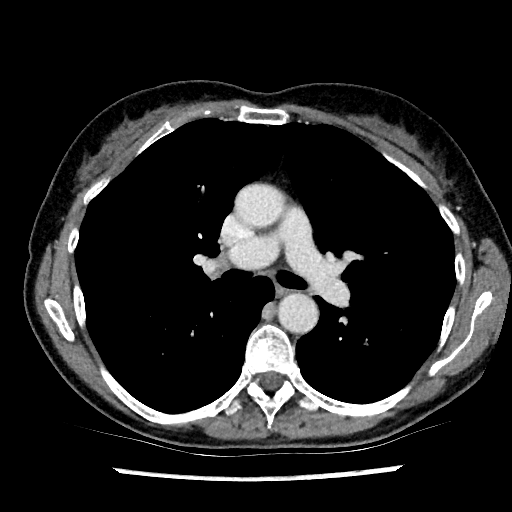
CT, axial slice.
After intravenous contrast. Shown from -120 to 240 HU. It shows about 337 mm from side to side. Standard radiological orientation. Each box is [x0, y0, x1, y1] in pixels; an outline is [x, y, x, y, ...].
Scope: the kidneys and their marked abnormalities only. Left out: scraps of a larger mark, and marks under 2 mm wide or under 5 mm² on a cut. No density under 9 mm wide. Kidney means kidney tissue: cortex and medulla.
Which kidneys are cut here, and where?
This slice is about 15 cm above the level of the kidneys and shows no kidney.
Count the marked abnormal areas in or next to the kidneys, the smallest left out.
None.